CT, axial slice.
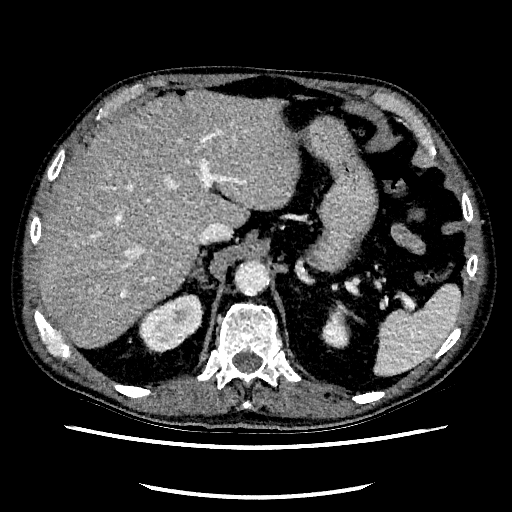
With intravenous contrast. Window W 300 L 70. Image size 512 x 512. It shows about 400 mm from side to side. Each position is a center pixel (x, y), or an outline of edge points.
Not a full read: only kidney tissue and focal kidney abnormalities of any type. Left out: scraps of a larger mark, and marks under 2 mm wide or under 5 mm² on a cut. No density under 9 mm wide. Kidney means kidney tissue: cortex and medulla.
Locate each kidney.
Right kidney tissue: outline (182, 296) (195, 296) (200, 301) (202, 310) (201, 324) (197, 327) (195, 332) (188, 335) (178, 346) (167, 349) (163, 352) (157, 352) (154, 349) (151, 349) (147, 346) (145, 341) (141, 337) (140, 329) (142, 321) (151, 311), cut through its upper pole. Left kidney tissue: outline (340, 303) (341, 305) (346, 306) (348, 311) (346, 315) (346, 324) (348, 326) (349, 330) (349, 342) (347, 346) (338, 348) (325, 342) (323, 338) (323, 328) (326, 320) (329, 318) (330, 311), cut through its upper pole.
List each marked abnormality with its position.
No focal abnormality is recorded in either kidney on this cut.